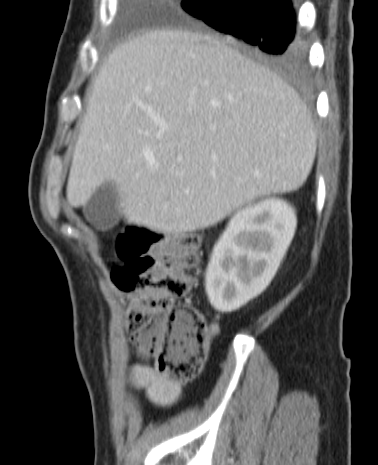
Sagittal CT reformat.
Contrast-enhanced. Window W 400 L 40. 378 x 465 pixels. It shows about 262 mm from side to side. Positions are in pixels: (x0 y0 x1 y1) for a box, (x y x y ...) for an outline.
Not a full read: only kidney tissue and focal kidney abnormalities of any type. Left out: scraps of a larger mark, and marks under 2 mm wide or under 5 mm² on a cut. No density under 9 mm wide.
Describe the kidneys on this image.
The right renal parenchyma is at (203 197 298 313).
No lesion is recorded in the right kidney on this cut.